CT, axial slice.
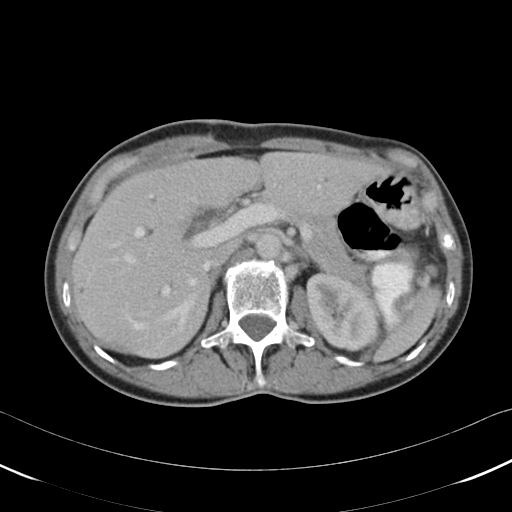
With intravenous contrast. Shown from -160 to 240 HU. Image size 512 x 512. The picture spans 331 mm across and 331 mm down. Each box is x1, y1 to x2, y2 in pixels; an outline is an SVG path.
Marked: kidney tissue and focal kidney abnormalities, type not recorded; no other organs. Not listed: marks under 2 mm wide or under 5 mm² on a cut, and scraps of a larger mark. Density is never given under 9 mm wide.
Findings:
No right kidney on this image. Left kidney x1=305 y1=272 x2=378 y2=351, at the level of its upper third.
No focal abnormality is marked in the left kidney on this image.